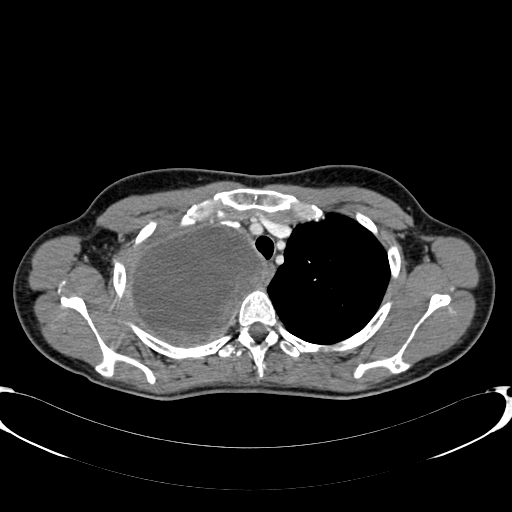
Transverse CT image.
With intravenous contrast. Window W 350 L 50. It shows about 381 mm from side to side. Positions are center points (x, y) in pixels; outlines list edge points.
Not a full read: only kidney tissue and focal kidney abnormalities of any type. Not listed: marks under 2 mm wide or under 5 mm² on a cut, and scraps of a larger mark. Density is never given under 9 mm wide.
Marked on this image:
The slice lies above the level of the kidneys, by about 21 cm; no kidney tissue is cut.